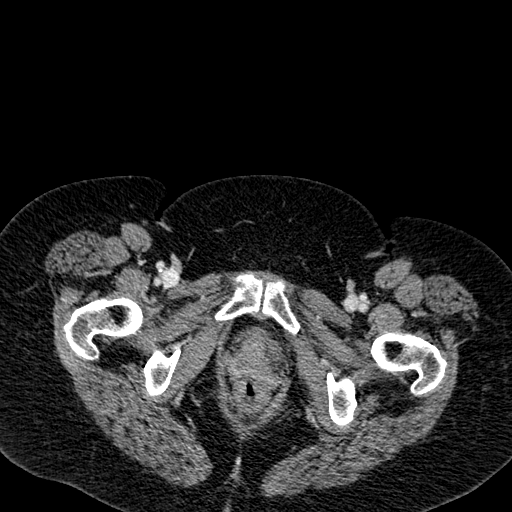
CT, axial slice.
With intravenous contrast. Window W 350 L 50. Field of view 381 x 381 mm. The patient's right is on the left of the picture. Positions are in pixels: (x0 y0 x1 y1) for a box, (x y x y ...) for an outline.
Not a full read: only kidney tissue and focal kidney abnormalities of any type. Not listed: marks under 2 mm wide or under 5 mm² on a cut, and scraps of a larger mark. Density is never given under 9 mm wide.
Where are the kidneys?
This slice is roughly 18 cm below the level of the kidneys and shows no kidney.
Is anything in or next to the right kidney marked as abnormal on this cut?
No.
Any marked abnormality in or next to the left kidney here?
No.